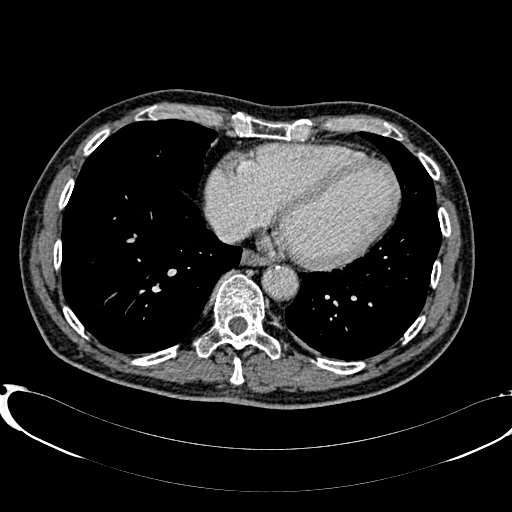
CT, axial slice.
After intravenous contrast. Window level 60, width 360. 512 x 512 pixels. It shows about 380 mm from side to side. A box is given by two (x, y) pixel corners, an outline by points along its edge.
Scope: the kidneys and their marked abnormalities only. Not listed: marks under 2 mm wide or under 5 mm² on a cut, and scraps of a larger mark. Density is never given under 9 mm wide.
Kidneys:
No kidney is on this slice, which lies about 12 cm above the level of the kidney.